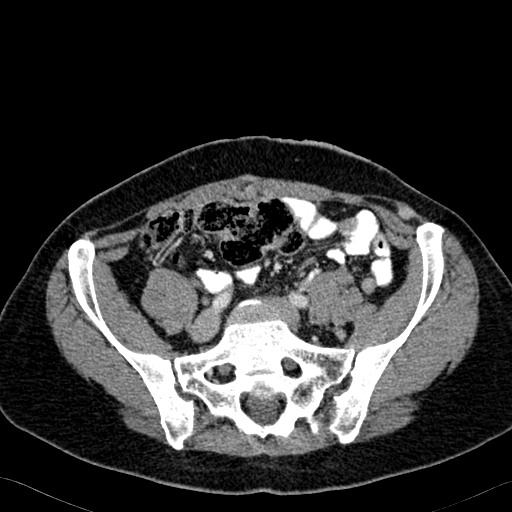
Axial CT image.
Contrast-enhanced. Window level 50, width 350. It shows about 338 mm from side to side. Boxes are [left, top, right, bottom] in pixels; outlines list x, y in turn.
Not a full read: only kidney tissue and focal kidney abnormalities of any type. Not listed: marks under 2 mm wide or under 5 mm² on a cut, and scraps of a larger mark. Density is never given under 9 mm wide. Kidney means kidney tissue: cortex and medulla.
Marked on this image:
The slice lies below the level of the kidneys, by roughly 6 cm; no kidney tissue is cut.